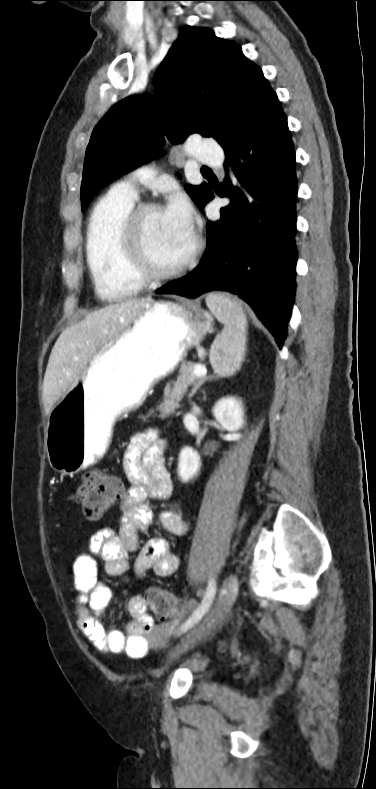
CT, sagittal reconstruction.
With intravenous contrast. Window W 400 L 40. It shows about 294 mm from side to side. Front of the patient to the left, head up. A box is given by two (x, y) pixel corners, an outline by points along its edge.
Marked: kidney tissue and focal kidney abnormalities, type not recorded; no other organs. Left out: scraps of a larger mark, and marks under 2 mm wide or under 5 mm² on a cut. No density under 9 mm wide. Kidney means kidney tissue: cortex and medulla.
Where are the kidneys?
Left kidney tissue: in two parts, outline (185, 448) (191, 448) (194, 450) (197, 453) (202, 462) (199, 470) (195, 475) (187, 481) (184, 481) (180, 478) (179, 469) (177, 464) (180, 453) and outline (228, 398) (238, 399) (244, 408) (244, 422) (239, 428) (233, 431) (228, 431) (221, 427) (221, 425) (216, 419) (213, 410) (215, 405) (219, 401).
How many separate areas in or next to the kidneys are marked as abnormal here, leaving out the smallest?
None.
The left kidney shows no marked abnormality here.